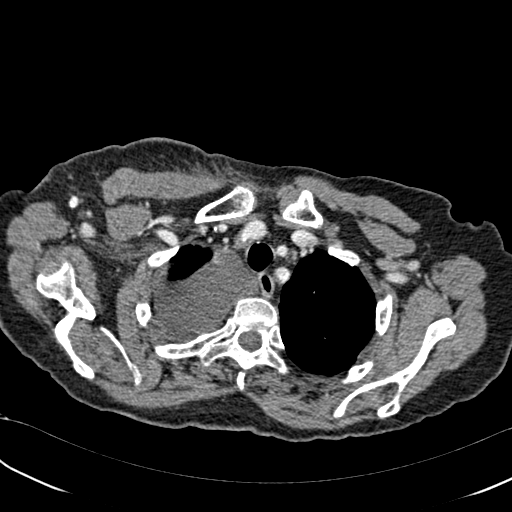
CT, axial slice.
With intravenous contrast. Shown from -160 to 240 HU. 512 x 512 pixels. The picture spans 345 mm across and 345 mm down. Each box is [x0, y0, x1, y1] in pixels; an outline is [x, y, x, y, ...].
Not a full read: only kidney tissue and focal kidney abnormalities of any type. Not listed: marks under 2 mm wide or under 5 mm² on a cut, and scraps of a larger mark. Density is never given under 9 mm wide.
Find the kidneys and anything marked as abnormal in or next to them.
No kidney is on this slice, which lies roughly 22 cm above the level of the kidney.